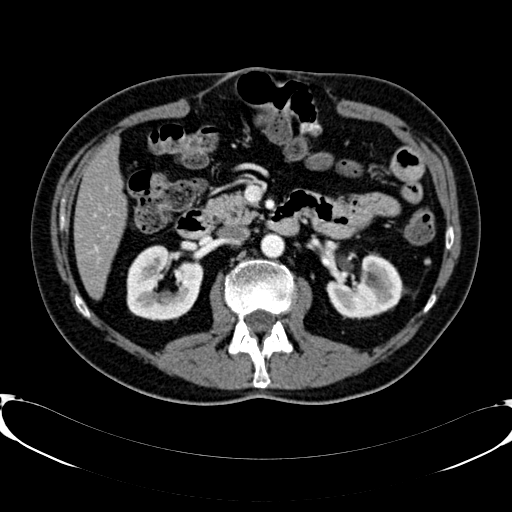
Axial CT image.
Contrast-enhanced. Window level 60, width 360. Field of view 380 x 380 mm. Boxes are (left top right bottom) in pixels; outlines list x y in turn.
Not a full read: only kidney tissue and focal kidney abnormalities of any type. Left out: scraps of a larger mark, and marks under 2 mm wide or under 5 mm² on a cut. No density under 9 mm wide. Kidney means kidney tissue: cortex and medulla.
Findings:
The right renal parenchyma is at (126 245 205 321), cut through its middle third. The left renal parenchyma is at (324 252 404 320), at the level of its middle third.
No focal lesion is recorded in either kidney on this cut.